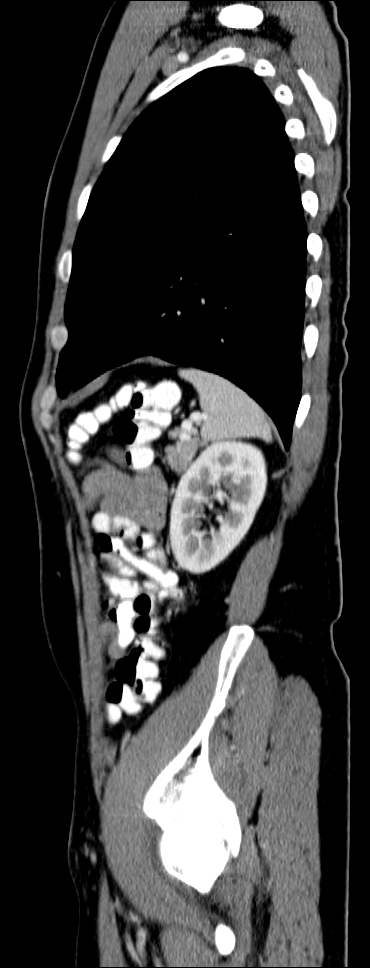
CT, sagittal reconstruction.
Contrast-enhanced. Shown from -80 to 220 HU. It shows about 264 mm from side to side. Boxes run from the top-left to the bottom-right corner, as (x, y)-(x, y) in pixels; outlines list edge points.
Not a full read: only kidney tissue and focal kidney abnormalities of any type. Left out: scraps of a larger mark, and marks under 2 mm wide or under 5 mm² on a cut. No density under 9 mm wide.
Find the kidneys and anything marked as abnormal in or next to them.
Left kidney (168, 438)-(269, 576).
No focal abnormality is recorded in the left kidney on this cut.